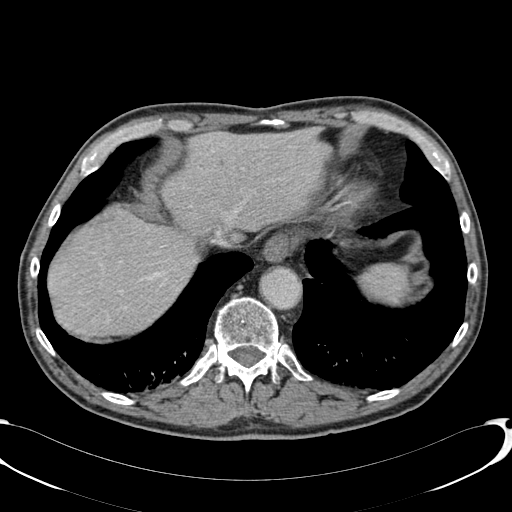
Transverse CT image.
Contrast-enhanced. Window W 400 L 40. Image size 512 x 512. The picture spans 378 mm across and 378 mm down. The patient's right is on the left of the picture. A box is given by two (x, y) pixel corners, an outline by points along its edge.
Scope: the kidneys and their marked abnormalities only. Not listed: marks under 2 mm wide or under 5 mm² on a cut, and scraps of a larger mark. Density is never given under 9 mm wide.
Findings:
The slice lies above the level of the kidneys, by about 4 cm; no kidney tissue is cut.